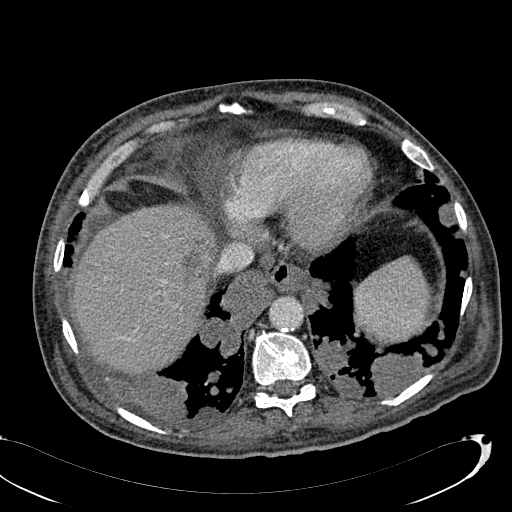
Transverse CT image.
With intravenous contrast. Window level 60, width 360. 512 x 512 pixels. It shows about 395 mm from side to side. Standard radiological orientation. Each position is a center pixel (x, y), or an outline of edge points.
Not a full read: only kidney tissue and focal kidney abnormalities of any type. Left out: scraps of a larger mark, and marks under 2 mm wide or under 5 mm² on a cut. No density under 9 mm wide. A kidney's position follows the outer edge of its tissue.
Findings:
The slice lies above the level of the kidneys, by about 4 cm; no kidney tissue is cut.